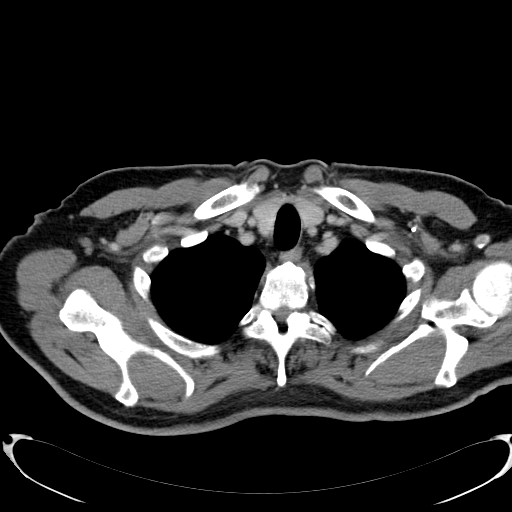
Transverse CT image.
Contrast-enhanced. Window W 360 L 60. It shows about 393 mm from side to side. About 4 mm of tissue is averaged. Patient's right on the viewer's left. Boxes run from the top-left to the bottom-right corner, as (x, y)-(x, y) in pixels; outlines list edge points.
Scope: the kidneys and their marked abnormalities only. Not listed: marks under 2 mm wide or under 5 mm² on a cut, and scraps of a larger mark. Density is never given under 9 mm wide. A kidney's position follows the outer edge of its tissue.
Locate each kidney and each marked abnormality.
The slice lies above the level of the kidneys, by about 27 cm; no kidney tissue is cut.